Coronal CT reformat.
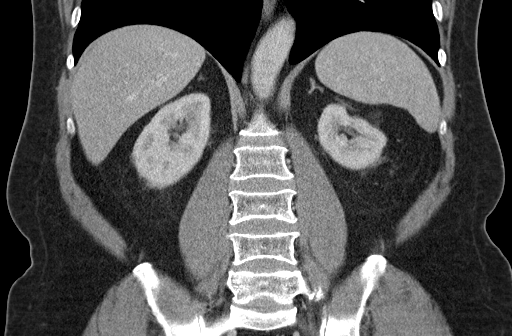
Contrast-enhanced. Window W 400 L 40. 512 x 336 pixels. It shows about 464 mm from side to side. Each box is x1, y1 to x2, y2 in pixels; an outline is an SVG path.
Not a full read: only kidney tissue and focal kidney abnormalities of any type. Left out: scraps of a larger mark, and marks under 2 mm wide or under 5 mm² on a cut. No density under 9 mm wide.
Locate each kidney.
Right kidney tissue: outline M190 94H205L210 100V136L200 159L182 178L166 187H154L143 180L138 170L133 164L132 153L135 146V142L146 125L159 110L171 102L185 95Z. Left kidney tissue: outline M331 104H338L345 107L349 115L357 116L367 121L384 133L387 142L381 155L373 164L360 168L346 167L334 161L332 156L323 147L318 134V122L324 109Z.
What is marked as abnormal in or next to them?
The right kidney shows no marked focal lesion here.